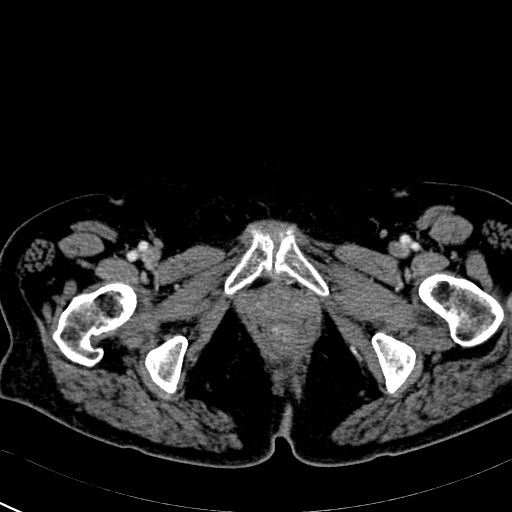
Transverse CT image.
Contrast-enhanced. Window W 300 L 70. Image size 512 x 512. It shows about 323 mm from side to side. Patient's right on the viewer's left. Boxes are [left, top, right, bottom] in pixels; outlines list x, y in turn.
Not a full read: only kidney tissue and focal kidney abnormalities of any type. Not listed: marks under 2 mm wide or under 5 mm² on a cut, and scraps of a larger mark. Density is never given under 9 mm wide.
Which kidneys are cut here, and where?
This slice is roughly 19 cm below the level of the kidneys and shows no kidney.
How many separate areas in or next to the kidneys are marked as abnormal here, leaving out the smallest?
None.